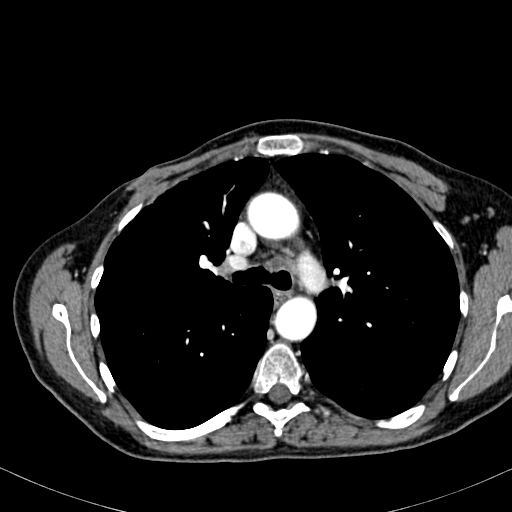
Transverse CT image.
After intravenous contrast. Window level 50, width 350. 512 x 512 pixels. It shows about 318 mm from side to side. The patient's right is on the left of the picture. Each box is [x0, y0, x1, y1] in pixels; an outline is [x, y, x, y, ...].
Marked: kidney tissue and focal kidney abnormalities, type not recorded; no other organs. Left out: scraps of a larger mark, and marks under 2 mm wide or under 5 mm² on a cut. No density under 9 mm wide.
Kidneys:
No kidney is on this slice, which lies roughly 16 cm above the level of the kidneys.